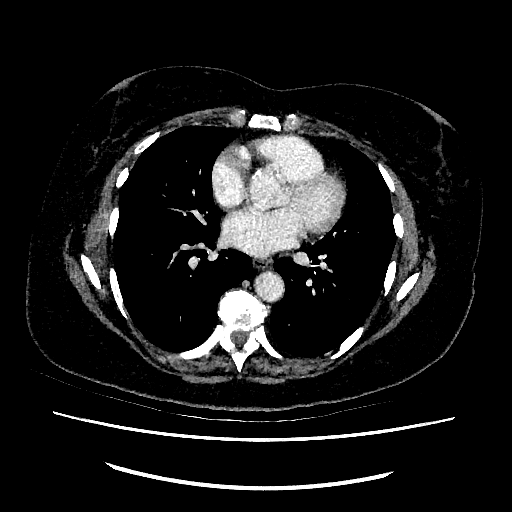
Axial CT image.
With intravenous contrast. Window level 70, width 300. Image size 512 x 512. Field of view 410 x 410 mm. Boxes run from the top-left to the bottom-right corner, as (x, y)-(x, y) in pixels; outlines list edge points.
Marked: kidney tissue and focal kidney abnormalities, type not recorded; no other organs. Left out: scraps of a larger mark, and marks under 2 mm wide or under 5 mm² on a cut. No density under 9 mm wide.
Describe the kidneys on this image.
The slice lies above the level of the kidneys, by roughly 10 cm; no kidney tissue is cut.